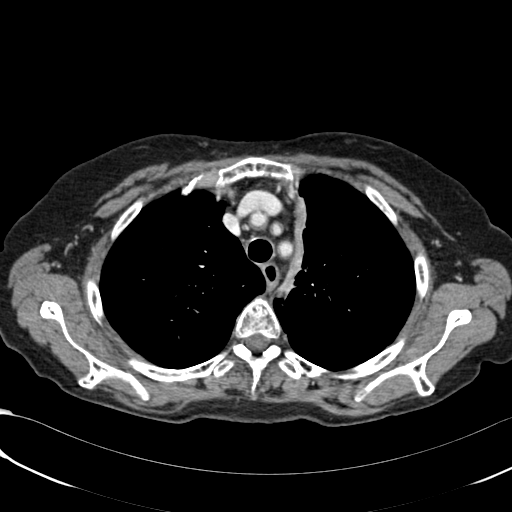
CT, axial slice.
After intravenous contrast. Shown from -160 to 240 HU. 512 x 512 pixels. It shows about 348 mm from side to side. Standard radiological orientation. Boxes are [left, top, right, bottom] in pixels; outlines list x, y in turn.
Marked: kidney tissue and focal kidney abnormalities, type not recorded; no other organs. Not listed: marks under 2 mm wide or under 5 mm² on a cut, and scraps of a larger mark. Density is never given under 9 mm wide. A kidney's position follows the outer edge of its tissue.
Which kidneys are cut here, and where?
The slice lies above the level of the kidneys, by roughly 21 cm; no kidney tissue is cut.
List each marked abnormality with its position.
None.